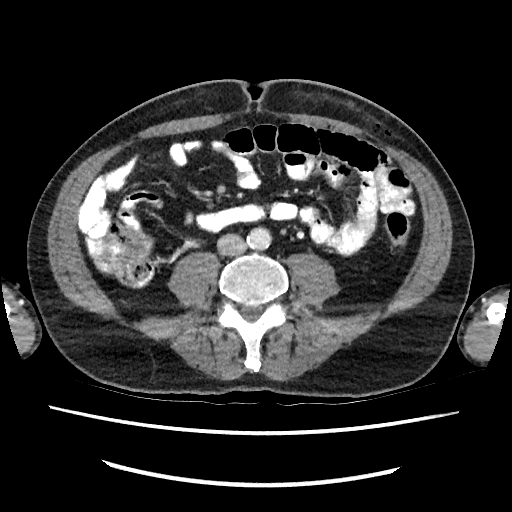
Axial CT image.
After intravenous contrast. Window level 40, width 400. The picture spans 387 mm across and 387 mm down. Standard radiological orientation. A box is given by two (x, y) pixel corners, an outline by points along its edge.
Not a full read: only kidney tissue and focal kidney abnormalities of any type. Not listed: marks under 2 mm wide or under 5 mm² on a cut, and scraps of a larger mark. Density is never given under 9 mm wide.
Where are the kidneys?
This slice is roughly 3 cm below the level of the kidney and shows no kidney.
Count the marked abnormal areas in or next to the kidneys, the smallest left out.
None.